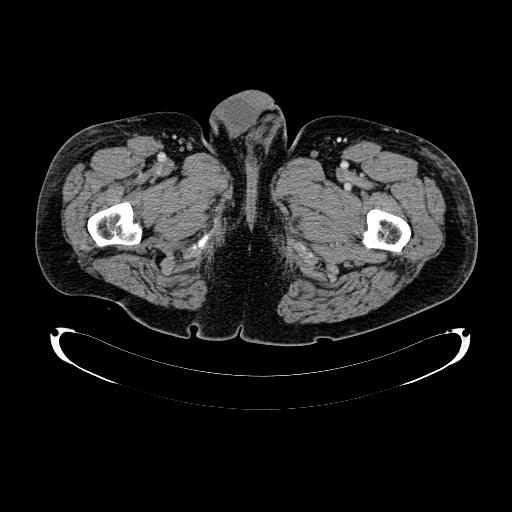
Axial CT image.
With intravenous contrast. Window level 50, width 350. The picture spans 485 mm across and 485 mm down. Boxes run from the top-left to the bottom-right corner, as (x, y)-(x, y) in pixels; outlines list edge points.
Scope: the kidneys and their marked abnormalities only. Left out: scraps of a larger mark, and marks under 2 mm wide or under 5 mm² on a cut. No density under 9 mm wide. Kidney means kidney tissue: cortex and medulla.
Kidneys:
The slice lies below the level of the kidneys, by about 23 cm; no kidney tissue is cut.